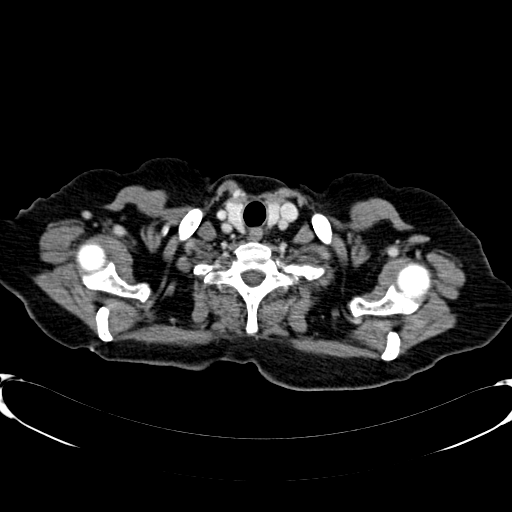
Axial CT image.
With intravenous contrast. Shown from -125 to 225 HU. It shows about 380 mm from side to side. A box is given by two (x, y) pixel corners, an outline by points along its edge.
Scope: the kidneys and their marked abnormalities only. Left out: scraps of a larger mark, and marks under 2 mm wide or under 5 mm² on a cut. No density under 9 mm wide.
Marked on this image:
No kidney is on this slice, which lies about 30 cm above the level of the kidney.